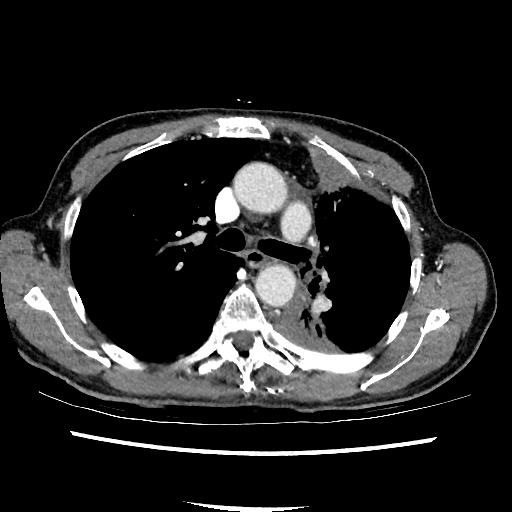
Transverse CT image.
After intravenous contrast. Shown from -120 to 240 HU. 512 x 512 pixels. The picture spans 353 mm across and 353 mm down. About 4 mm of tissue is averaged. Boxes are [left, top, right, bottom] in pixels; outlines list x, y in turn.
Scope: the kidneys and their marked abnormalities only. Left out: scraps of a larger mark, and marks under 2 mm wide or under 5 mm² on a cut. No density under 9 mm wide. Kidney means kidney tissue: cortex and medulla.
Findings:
This slice is roughly 15 cm above the level of the kidneys and shows no kidney.